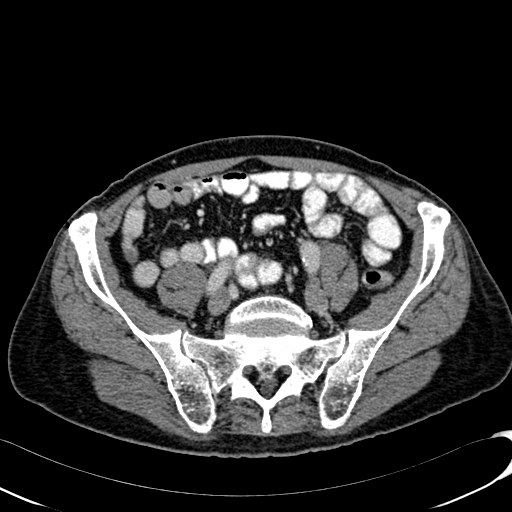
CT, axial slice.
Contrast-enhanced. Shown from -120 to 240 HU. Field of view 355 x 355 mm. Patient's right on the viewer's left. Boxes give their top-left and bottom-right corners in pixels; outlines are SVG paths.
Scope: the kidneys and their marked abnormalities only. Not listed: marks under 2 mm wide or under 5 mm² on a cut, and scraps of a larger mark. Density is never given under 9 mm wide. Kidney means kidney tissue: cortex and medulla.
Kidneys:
This slice is roughly 7 cm below the level of the kidneys and shows no kidney.